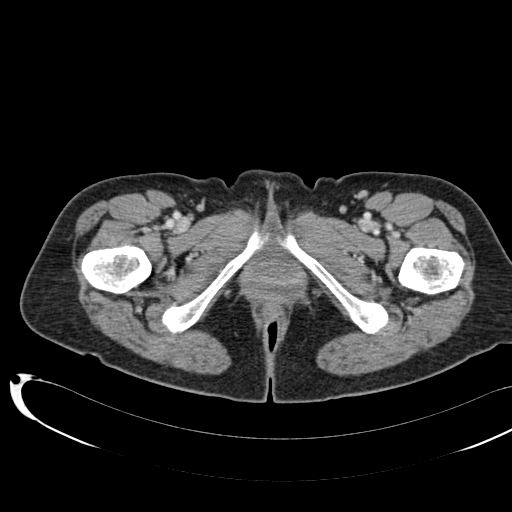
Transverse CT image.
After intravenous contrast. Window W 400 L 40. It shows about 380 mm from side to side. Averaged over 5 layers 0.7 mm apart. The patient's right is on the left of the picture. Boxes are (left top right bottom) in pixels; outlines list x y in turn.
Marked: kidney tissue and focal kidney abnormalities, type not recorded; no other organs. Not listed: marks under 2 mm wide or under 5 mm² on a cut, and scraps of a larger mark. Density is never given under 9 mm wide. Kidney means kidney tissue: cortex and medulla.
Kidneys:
This slice is roughly 21 cm below the level of the kidneys and shows no kidney.